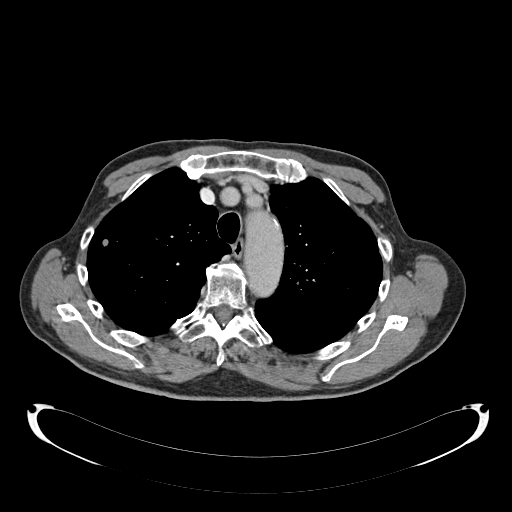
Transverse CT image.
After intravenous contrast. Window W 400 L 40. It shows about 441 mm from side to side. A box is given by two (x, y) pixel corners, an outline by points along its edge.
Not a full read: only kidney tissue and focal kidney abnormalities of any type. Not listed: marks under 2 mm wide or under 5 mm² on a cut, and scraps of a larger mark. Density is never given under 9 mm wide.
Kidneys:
This slice is roughly 20 cm above the level of the kidneys and shows no kidney.